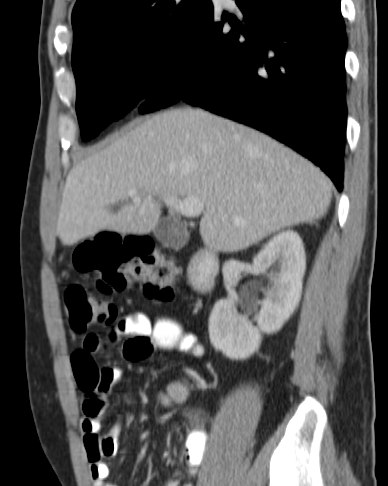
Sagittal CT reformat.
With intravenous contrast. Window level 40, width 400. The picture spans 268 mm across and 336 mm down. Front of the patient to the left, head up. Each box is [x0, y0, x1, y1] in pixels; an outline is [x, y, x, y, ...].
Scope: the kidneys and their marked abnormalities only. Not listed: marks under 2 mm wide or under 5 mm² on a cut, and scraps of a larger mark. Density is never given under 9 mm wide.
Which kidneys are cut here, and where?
Right kidney tissue: outline [285, 231, 293, 231, 298, 234, 304, 249, 306, 259, 306, 269, 301, 281, 299, 303, 295, 310, 282, 325, 279, 332, 262, 334, 258, 341, 258, 347, 253, 354, 246, 360, 233, 360, 217, 349, 211, 341, 208, 323, 212, 310, 217, 301, 221, 299, 232, 300, 233, 306, 231, 310, 233, 312, 236, 313, 239, 317, 247, 318, 254, 326, 256, 326, 258, 324, 260, 311, 266, 295, 272, 292, 273, 284, 278, 279, 282, 269, 276, 261, 275, 261, 268, 269, 255, 269, 254, 259, 275, 235].
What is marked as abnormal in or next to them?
No abnormality is recorded in the right kidney on this cut.